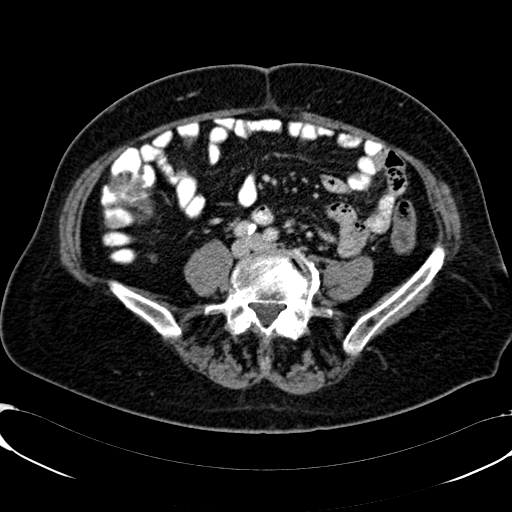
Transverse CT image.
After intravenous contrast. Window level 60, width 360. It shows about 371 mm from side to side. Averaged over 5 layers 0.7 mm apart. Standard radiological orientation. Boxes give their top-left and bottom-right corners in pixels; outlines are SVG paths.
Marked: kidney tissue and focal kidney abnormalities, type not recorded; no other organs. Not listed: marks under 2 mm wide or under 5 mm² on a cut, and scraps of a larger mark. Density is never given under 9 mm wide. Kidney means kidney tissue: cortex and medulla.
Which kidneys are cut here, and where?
No kidney is on this slice, which lies roughly 3 cm below the level of the kidneys.
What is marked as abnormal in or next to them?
None.